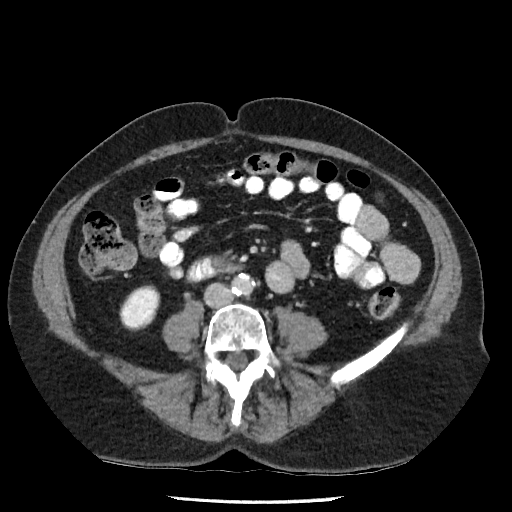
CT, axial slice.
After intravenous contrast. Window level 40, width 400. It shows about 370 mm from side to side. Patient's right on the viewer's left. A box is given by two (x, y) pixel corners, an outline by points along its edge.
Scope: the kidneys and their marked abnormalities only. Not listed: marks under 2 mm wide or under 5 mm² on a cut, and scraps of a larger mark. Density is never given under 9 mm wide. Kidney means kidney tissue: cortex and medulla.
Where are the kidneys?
Right kidney tissue: outline (144, 288) (150, 288) (155, 292) (158, 300) (156, 310) (148, 324) (140, 328) (128, 328) (122, 320) (122, 312) (125, 304) (137, 290), cut through its lower pole. No left kidney on this image.
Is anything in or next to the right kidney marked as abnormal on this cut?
No. No focal abnormality is marked in the right kidney on this image.
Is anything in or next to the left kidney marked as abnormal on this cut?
No.